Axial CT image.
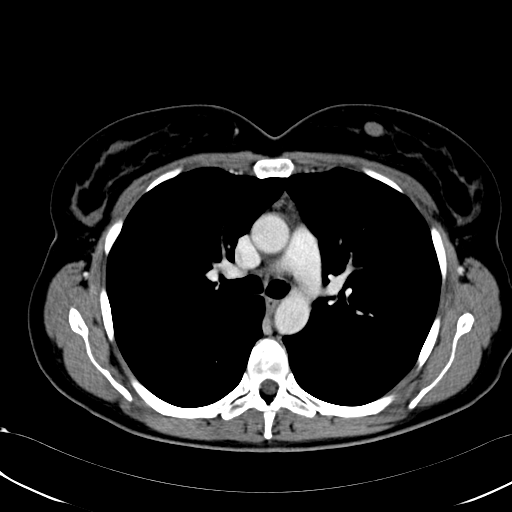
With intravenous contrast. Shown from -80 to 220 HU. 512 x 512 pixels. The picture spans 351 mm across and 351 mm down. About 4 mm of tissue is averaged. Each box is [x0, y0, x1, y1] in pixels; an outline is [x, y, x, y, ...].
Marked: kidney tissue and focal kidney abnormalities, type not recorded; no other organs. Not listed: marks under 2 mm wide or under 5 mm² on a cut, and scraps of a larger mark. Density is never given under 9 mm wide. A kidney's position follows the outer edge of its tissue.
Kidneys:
The slice lies above the level of the kidneys, by about 14 cm; no kidney tissue is cut.